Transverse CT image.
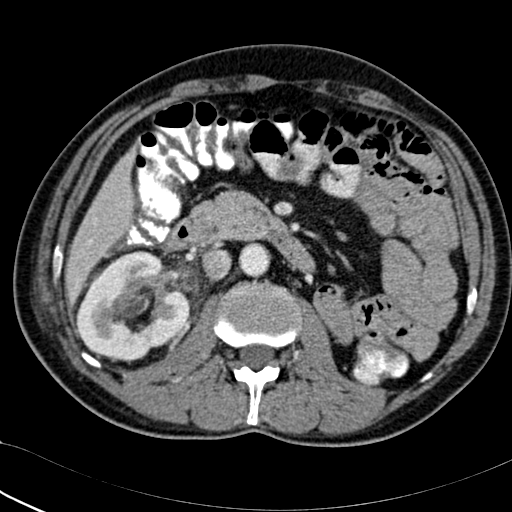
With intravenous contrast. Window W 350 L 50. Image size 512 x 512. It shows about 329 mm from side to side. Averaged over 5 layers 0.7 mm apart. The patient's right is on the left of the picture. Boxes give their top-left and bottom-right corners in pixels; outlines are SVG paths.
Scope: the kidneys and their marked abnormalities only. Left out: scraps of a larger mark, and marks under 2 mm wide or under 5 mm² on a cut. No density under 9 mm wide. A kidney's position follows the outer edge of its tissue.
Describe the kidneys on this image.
Right kidney tissue: outline M136 252H145L152 254L155 256V258H158L160 262H162L160 264V281H162L163 286H159V277H158L157 282V277H156V282L154 276L146 285L141 284L131 288L128 293L122 295L120 307V297H118L113 302L112 307L114 308V311L120 320V323L134 332L142 330L151 325L155 320V317L168 319L172 315V312L174 310V307L172 305L166 304L164 300V297L166 296L165 294L168 292L178 293L184 298H185L187 296L189 302V322L188 326H186V328L174 341L167 342L160 346L150 347L148 349V353L145 356L141 357L140 359L122 361L118 360L117 358L96 352L88 347L83 339H81L80 332L77 328V312L78 310H80L82 300L83 301L92 290L97 277L104 273L111 265L120 260V258L125 254Z. The left renal fossa holds no kidney.
| Finding | Site and notes | Size | Density | Location |
|---|---|---|---|---|
| lesion, right kidney | medial part | 23 mm | about 65 HU inside, hypodense to the adjacent parenchyma (155 HU) | outline M153 286L156 287L162 286L165 290V295L166 297L164 298L165 302L169 305L174 306V311L172 313V316L169 319L158 318L151 314L156 298L154 297L156 295L153 291Z |